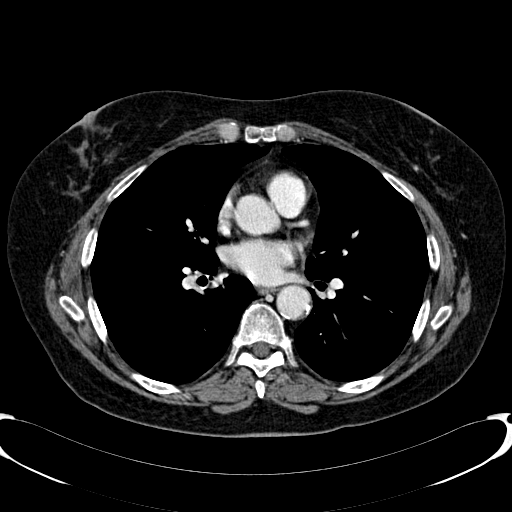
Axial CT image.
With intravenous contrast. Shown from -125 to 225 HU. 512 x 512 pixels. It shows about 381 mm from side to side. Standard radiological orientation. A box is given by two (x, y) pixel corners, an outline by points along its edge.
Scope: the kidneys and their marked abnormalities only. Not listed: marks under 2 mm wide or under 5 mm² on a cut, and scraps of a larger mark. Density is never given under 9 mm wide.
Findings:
No kidney is on this slice, which lies about 12 cm above the level of the kidney.